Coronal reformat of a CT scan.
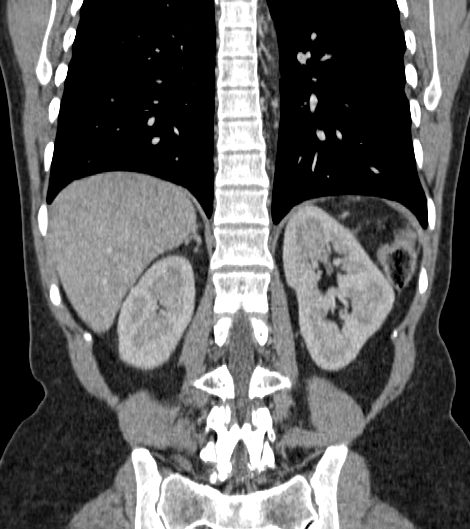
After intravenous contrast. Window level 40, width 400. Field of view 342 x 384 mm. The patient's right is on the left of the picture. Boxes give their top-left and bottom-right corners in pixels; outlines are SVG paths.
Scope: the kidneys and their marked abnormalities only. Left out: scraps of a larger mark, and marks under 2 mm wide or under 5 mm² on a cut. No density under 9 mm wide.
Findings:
Right kidney tissue: outline M165 256H185L192 263L196 296L194 303V312L188 328L178 342L169 359L153 370H141L125 361H122L118 355V321L125 305L127 296L133 287L152 264Z. Left kidney tissue: outline M305 204H313L326 211L339 221L355 237L368 254L371 261L375 264L388 281L393 291V294L396 298L392 309L389 311L385 319V322L378 329L377 332L369 338L363 346L358 357L349 365L338 372H325L309 357L299 324V307L296 301V294L285 280V270L283 268V264L285 259L286 223L293 211L299 209Z.
No focal abnormality is marked in either kidney on this image.